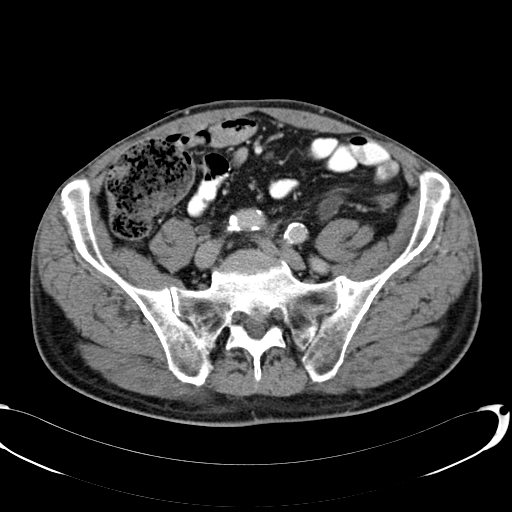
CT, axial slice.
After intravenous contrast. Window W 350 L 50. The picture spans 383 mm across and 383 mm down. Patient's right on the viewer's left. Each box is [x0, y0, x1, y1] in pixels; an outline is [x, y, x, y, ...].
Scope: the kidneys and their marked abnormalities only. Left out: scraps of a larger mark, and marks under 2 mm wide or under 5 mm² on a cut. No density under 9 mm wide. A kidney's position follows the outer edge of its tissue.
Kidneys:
This slice is less than 3 cm below the level of the kidneys and shows no kidney.